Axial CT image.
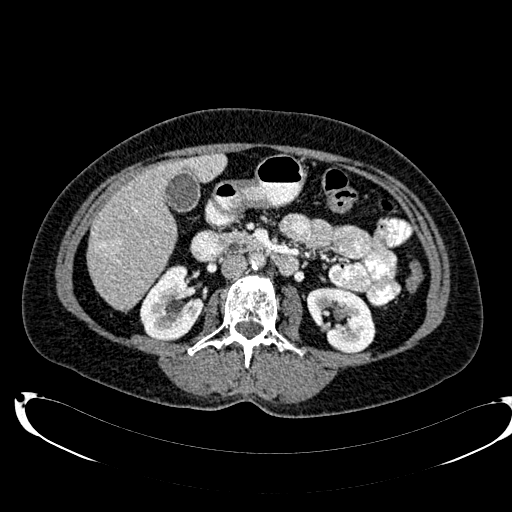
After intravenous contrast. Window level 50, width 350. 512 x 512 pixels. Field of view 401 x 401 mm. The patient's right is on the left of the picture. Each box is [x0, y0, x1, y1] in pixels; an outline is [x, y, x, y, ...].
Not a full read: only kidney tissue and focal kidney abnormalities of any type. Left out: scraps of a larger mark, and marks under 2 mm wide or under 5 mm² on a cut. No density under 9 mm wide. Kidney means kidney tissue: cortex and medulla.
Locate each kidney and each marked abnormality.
Right kidney tissue: outline [181, 267, 184, 267, 186, 271, 184, 283, 181, 289, 167, 301, 167, 306, 173, 313, 177, 316, 179, 315, 180, 317, 191, 309, 196, 300, 201, 301, 202, 309, 197, 320, 195, 320, 193, 326, 187, 333, 173, 341, 155, 340, 149, 334, 147, 335, 142, 318, 142, 306, 155, 285, 167, 273, 176, 268]. Left kidney tissue: outline [319, 289, 345, 290, 359, 297, 364, 302, 372, 316, 372, 320, 375, 327, 374, 337, 368, 346, 360, 351, 349, 352, 340, 350, 330, 343, 327, 337, 327, 332, 330, 330, 346, 329, 350, 324, 350, 322, 345, 318, 343, 320, 336, 320, 333, 315, 333, 310, 329, 307, 326, 308, 322, 312, 322, 325, 315, 321, 307, 305, 307, 298, 313, 291, 317, 291].
No focal abnormality is marked in either kidney on this image.